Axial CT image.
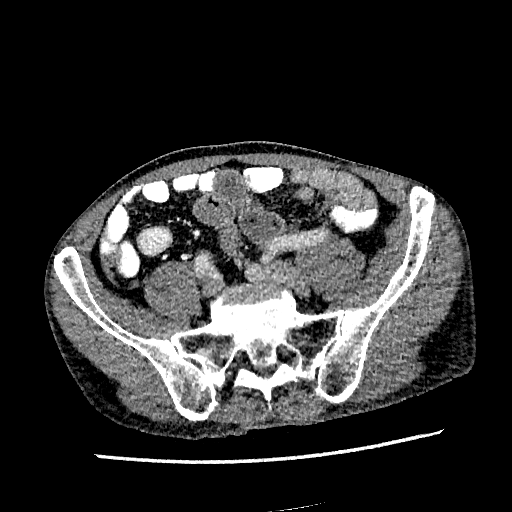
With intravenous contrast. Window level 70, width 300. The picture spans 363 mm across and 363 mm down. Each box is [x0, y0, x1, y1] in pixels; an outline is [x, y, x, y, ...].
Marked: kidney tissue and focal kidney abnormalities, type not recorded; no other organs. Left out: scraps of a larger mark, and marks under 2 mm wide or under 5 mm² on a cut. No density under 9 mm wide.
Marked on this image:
The slice lies below the level of the kidneys, by roughly 5 cm; no kidney tissue is cut.